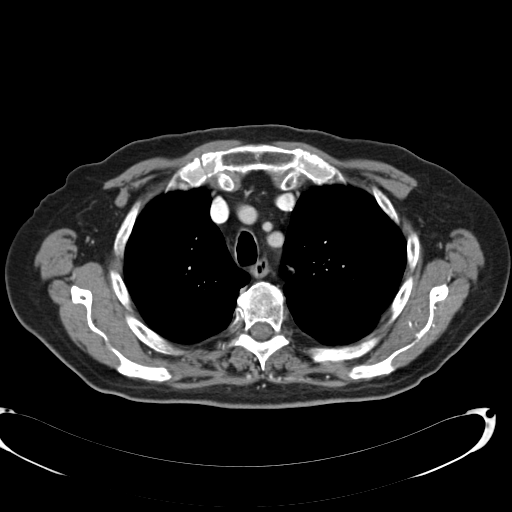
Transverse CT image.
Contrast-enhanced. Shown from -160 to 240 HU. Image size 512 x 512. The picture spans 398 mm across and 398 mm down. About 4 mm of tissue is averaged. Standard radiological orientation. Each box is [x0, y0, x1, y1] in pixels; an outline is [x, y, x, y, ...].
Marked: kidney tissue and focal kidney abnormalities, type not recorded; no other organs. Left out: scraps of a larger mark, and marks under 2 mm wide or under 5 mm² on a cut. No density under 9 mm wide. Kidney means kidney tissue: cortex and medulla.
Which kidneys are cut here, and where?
This slice is about 21 cm above the level of the kidneys and shows no kidney.
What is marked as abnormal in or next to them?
None.